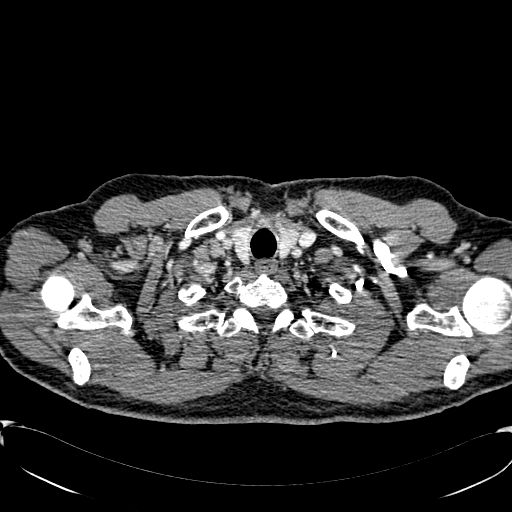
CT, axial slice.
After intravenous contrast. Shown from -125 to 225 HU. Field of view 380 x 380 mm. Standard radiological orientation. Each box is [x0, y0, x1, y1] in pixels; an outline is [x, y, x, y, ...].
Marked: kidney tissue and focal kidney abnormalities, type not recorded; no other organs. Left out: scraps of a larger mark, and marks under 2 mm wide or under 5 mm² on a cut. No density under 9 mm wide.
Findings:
This slice is about 26 cm above the level of the kidney and shows no kidney.